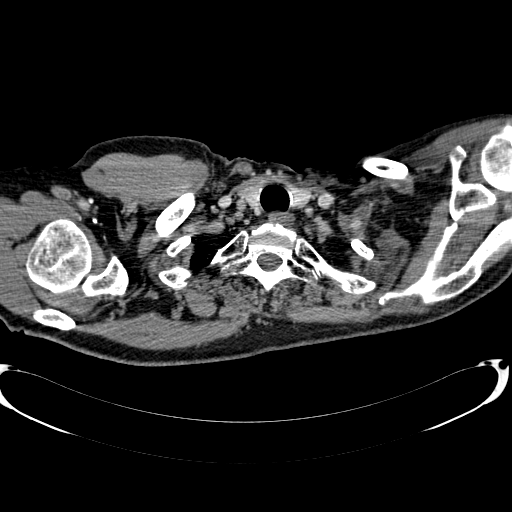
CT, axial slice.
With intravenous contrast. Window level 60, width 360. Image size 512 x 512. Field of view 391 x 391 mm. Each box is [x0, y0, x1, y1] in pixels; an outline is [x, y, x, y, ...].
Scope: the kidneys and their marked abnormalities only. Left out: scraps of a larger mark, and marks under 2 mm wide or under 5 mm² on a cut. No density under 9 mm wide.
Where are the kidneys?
No kidney is on this slice, which lies roughly 29 cm above the level of the kidneys.
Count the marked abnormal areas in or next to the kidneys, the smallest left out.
None.